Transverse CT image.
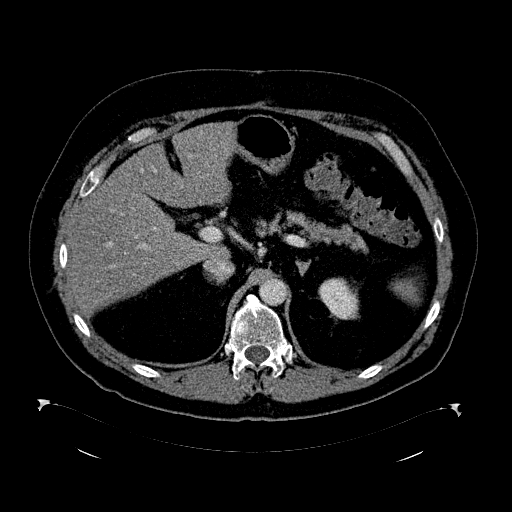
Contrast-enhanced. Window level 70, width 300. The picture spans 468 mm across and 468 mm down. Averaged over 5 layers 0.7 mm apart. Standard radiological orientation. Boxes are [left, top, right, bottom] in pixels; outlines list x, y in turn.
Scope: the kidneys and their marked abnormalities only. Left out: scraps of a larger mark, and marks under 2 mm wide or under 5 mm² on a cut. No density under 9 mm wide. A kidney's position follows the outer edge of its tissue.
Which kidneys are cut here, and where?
No right kidney on this image. The left renal parenchyma is at [317, 276, 360, 322]; the slice crosses its upper pole.
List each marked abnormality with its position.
No lesion is recorded in the left kidney on this cut.